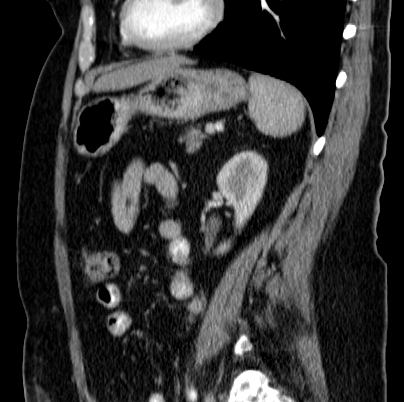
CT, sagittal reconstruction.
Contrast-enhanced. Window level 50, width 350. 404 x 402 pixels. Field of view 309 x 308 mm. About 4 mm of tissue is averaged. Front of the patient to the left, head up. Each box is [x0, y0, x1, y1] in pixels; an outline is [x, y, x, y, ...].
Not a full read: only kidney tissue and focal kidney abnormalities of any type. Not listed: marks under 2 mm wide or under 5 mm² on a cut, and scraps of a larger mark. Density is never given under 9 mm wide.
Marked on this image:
Left kidney tissue: outline [243, 151, 254, 151, 261, 155, 269, 167, 261, 200, 244, 226, 240, 229, 235, 229, 234, 208, 228, 202, 223, 193, 218, 189, 217, 176, 221, 168, 232, 155].
No focal abnormality is marked in the left kidney on this image.